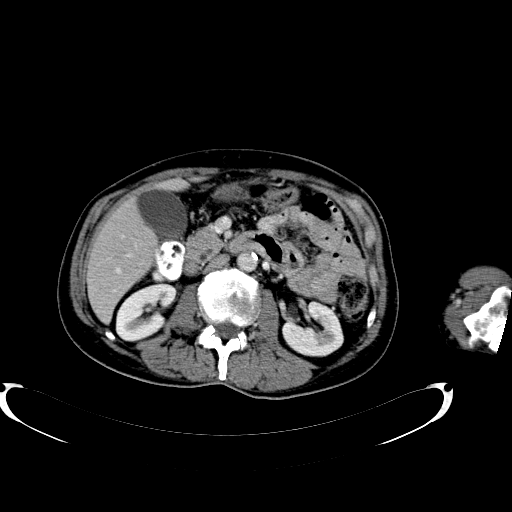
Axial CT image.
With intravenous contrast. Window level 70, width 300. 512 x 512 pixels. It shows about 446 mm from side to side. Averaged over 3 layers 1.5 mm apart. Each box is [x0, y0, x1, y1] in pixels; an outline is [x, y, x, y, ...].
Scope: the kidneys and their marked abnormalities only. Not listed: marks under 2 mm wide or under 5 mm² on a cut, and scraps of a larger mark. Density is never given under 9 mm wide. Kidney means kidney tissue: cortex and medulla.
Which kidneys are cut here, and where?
The right renal parenchyma is at [114, 282, 178, 343]. Left kidney [281, 300, 346, 359]; the slice crosses its interpolar region.
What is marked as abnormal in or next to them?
No focal abnormality is marked in either kidney on this image.